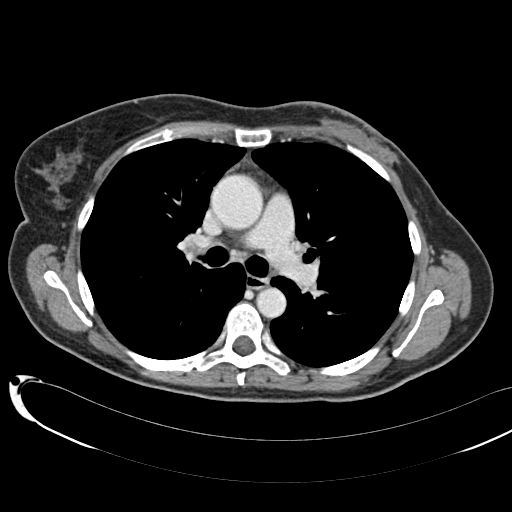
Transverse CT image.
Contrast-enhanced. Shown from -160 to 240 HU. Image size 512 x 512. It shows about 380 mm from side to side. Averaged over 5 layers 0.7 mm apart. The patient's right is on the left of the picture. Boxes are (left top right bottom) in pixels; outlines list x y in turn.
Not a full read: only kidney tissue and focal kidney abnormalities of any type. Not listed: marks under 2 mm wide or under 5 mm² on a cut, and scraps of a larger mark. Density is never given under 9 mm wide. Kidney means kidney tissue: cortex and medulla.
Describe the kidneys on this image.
This slice is about 15 cm above the level of the kidneys and shows no kidney.